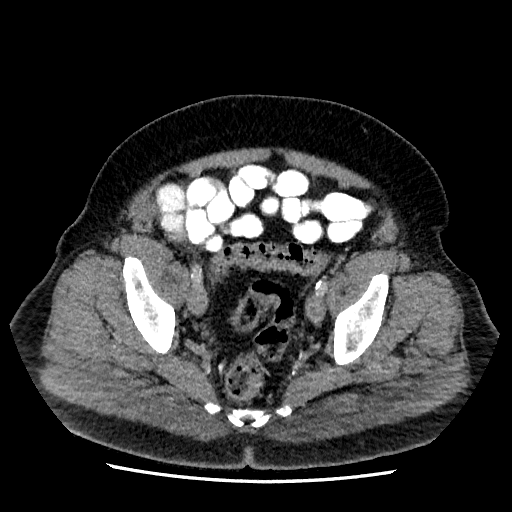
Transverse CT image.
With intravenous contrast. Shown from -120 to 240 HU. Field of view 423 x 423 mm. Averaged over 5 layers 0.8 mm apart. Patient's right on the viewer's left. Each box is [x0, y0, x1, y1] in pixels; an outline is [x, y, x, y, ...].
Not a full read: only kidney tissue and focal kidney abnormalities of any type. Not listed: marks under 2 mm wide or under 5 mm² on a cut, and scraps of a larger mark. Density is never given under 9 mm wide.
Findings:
This slice is roughly 10 cm below the level of the kidneys and shows no kidney.